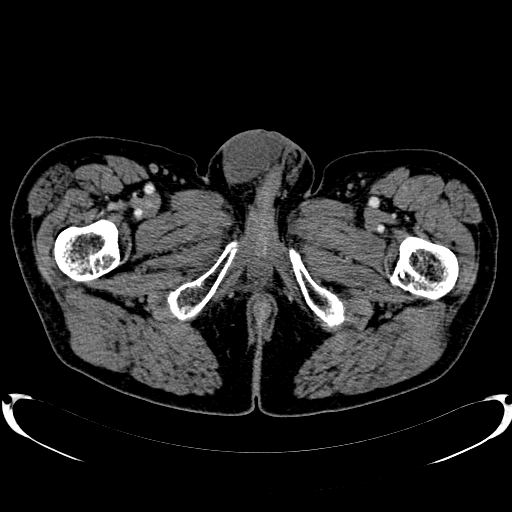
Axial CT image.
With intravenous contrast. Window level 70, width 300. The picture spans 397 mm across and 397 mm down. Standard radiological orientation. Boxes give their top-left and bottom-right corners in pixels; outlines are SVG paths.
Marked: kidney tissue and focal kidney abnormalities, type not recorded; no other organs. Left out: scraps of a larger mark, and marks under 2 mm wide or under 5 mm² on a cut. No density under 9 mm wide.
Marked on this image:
The slice lies below the level of the kidneys, by about 23 cm; no kidney tissue is cut.